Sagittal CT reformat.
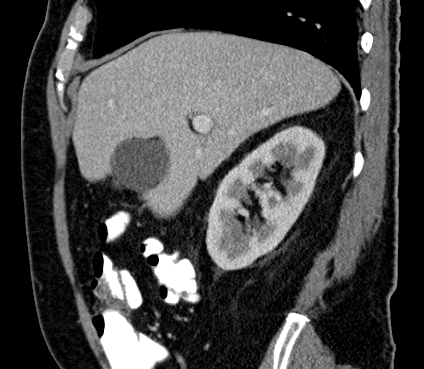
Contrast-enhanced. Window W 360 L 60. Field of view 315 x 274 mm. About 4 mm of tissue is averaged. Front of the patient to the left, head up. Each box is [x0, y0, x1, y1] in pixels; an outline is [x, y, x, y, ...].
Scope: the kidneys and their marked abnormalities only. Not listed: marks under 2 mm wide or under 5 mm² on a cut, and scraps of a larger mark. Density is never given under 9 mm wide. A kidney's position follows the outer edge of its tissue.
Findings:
Right kidney [204, 123, 327, 272].
No focal lesion is recorded in the right kidney on this cut.